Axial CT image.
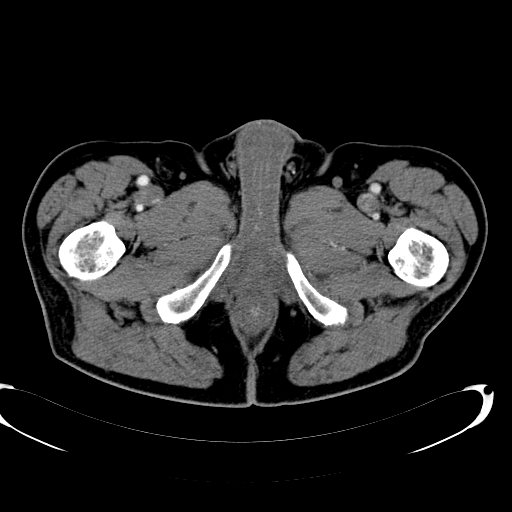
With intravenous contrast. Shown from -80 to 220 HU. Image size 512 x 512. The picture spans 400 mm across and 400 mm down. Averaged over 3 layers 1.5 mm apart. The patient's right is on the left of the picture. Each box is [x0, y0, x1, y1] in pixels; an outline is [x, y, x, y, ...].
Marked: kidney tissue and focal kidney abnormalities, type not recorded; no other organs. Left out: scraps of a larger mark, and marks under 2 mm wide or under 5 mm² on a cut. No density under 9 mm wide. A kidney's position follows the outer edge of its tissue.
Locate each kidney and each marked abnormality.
No kidney is on this slice, which lies about 23 cm below the level of the kidney.